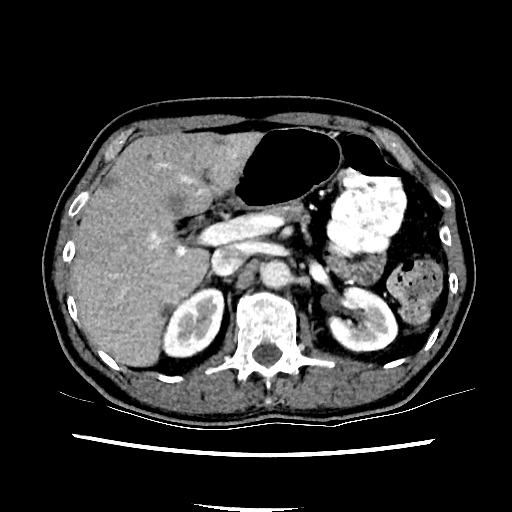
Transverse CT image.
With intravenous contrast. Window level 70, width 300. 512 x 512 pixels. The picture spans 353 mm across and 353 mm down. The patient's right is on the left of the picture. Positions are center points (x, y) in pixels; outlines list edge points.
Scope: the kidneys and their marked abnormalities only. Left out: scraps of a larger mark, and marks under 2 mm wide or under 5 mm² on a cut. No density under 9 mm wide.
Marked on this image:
Right kidney tissue: outline (205, 289) (218, 290) (224, 297) (223, 316) (218, 334) (203, 350) (197, 351) (190, 356) (186, 357) (171, 357) (165, 352) (164, 348) (164, 335) (165, 331) (167, 330) (168, 323) (170, 322) (171, 316) (174, 314) (177, 307) (184, 300) (188, 299) (193, 294) (199, 292) (200, 290), at the level of its upper pole. Left kidney tissue: outline (349, 287) (360, 287) (361, 289) (376, 294) (392, 310) (393, 315) (395, 316) (396, 324) (398, 325) (398, 332) (395, 339) (390, 344) (388, 344) (384, 349) (374, 351) (350, 350) (349, 348) (344, 347) (332, 335) (331, 330) (329, 329) (328, 321) (329, 318) (331, 318) (332, 316) (336, 316) (337, 318) (342, 319) (343, 321) (352, 323) (353, 325) (357, 325) (361, 316) (364, 314) (362, 309) (354, 309) (353, 307) (347, 305) (347, 301) (345, 300) (345, 290) (347, 290), at the level of its interpolar region.
No abnormality is recorded in either kidney on this cut.